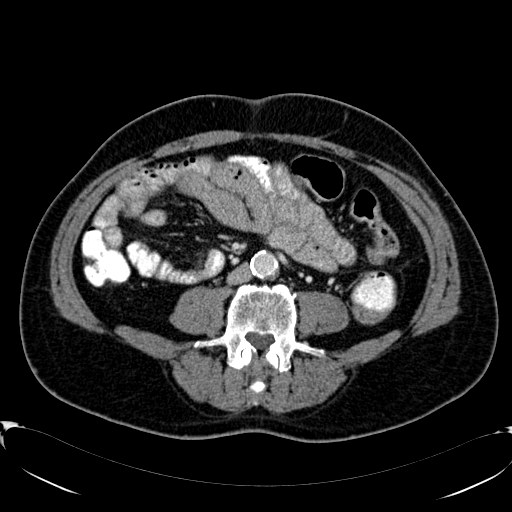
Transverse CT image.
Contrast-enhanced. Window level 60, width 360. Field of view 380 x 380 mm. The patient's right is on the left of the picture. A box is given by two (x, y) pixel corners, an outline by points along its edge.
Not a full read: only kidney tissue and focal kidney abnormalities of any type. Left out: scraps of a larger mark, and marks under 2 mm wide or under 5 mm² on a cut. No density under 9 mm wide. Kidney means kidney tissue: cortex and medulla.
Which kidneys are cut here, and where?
The slice lies below the level of the kidney, by less than 3 cm; no kidney tissue is cut.
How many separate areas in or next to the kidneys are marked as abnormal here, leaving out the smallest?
None.